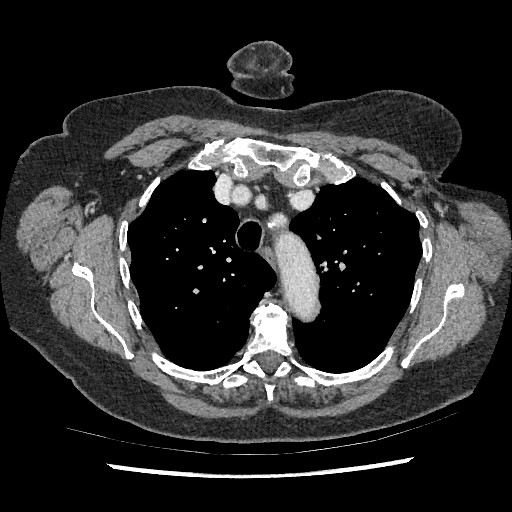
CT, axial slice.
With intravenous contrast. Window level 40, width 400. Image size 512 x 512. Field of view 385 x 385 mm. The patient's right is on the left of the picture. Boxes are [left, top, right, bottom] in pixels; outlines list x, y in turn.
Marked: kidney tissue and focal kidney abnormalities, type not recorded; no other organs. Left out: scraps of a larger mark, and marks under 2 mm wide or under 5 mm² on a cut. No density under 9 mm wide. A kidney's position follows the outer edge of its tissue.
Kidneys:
This slice is about 15 cm above the level of the kidneys and shows no kidney.